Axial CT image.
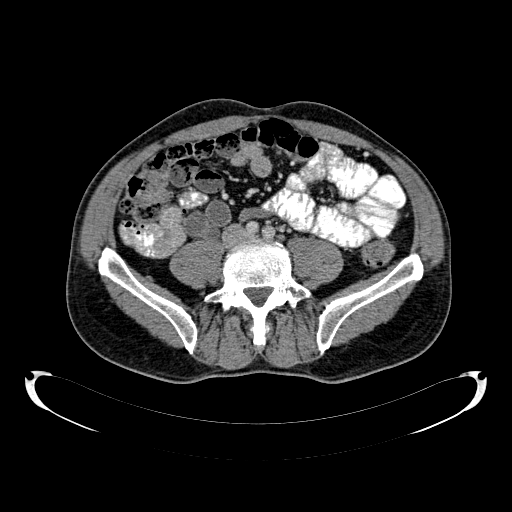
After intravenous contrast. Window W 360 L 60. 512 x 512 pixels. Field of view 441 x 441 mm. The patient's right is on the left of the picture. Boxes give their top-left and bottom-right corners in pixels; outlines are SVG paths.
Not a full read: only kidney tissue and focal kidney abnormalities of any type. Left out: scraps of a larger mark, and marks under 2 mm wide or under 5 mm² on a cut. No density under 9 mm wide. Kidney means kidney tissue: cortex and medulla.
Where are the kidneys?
This slice is less than 3 cm below the level of the kidneys and shows no kidney.
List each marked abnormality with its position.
None.